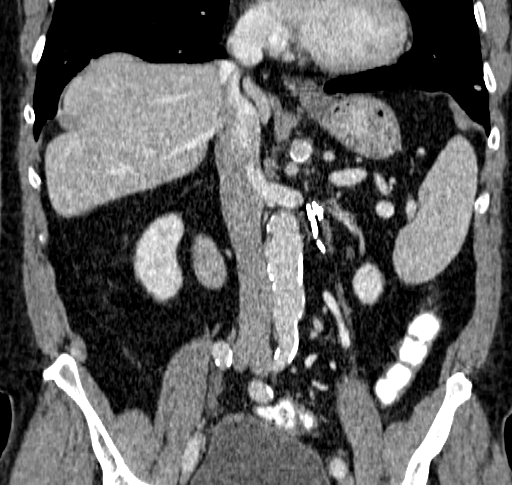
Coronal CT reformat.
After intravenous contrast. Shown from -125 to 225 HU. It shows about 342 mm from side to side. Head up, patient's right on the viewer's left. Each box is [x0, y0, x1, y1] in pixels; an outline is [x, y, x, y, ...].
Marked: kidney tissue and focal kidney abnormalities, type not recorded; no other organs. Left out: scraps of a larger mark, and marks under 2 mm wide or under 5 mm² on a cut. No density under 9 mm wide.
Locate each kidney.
The right renal parenchyma is at [133, 214, 185, 303]. Left kidney [351, 261, 384, 305].
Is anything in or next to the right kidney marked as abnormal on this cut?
No. No focal abnormality is recorded in the right kidney on this cut.
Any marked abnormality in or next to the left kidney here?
No. No focal abnormality is recorded in the left kidney on this cut.